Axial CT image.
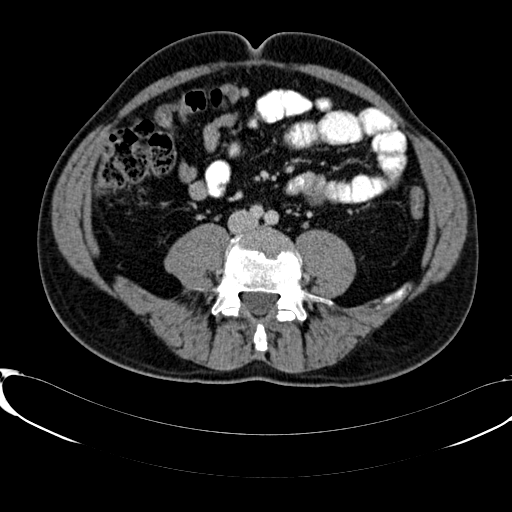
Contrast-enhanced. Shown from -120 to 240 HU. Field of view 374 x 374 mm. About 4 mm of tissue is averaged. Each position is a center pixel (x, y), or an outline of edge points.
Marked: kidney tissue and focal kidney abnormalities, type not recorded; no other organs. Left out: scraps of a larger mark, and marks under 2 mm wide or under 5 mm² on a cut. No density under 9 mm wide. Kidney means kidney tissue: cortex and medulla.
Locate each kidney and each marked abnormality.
No kidney is on this slice, which lies roughly 3 cm below the level of the kidneys.